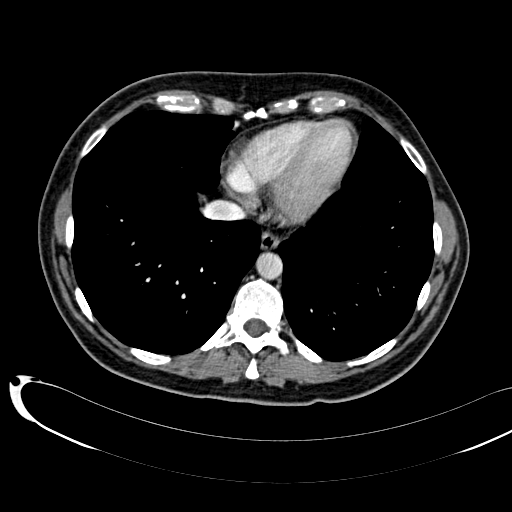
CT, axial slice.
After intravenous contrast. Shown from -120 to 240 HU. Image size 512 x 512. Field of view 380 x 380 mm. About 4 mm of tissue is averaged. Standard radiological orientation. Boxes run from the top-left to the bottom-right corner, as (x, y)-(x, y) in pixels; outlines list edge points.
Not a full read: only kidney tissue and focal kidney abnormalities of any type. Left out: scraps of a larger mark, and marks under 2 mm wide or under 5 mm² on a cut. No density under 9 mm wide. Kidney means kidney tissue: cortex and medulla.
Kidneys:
This slice is about 5 cm above the level of the kidneys and shows no kidney.